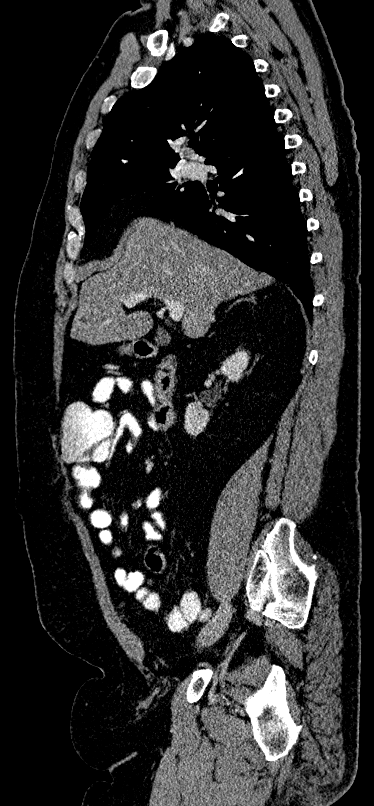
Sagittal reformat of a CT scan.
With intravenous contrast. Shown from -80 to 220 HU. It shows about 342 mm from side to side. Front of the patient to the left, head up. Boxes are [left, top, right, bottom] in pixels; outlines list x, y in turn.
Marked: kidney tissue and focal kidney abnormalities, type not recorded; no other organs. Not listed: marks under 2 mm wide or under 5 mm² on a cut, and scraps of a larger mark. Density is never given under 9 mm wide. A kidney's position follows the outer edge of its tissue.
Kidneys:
Right kidney tissue: in two parts, outline [190, 403, 200, 404, 205, 410, 210, 411, 209, 415, 210, 420, 203, 429, 202, 433, 198, 435, 188, 434, 184, 426, 186, 415, 186, 408, 187, 405] and outline [238, 351, 245, 351, 249, 355, 249, 365, 245, 369, 241, 379, 236, 381, 228, 379, 220, 369, 225, 360].
No focal abnormality is recorded in the right kidney on this cut.